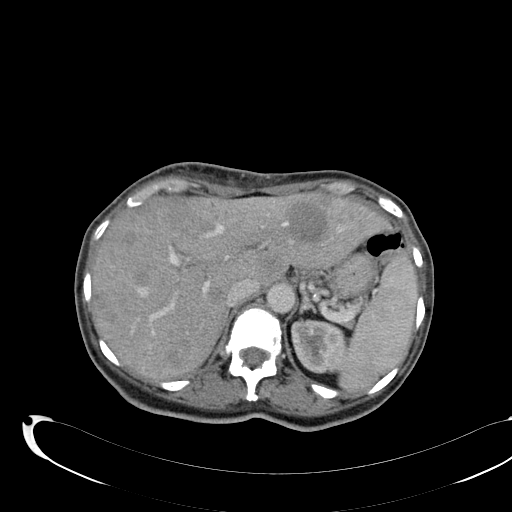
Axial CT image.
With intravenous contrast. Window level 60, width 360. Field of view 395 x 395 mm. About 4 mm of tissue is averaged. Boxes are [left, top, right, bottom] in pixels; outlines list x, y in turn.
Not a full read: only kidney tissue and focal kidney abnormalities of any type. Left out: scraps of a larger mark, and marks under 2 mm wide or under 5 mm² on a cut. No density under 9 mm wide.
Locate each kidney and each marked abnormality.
The right kidney is not seen on this cut. Left kidney tissue: [290, 320, 346, 374], at the level of its upper third.
No focal abnormality is marked in the left kidney on this image.